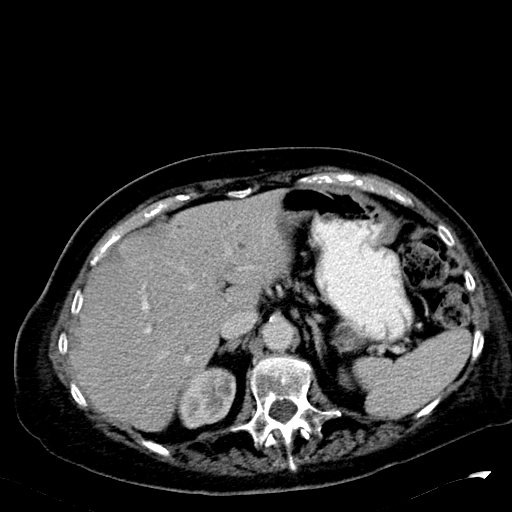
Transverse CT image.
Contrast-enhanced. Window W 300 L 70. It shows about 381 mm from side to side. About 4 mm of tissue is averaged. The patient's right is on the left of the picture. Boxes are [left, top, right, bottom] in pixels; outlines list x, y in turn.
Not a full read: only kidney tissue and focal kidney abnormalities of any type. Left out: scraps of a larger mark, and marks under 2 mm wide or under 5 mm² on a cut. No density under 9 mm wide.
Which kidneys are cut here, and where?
Right kidney tissue: outline [209, 368, 224, 369, 233, 374, 236, 379, 236, 394, 230, 410, 225, 417, 219, 421, 190, 429, 183, 424, 180, 418, 179, 403, 190, 384, 197, 379, 203, 371], at the level of its upper pole. Left kidney [338, 368, 355, 390].
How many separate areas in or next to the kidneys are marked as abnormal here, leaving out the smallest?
None.
No abnormality is recorded in either kidney on this cut.